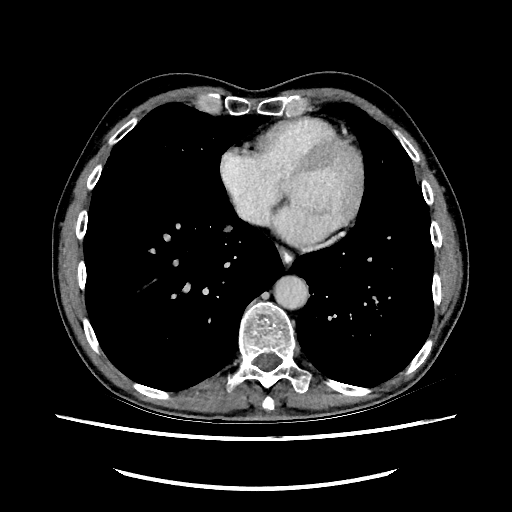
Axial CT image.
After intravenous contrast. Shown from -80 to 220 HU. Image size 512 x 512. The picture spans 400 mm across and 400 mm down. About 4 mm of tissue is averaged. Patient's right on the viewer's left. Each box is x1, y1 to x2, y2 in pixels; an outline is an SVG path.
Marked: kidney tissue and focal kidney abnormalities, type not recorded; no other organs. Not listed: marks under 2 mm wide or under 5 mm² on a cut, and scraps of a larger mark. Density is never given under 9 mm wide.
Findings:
This slice is about 6 cm above the level of the kidneys and shows no kidney.